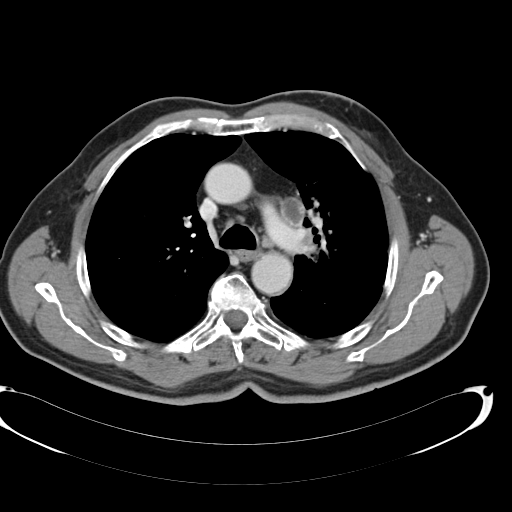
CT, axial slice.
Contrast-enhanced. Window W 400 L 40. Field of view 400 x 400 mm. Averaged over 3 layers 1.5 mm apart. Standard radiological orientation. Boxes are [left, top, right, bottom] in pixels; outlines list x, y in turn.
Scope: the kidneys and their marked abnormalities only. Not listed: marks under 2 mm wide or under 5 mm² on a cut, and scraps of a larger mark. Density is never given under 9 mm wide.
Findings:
The slice lies above the level of the kidney, by roughly 20 cm; no kidney tissue is cut.